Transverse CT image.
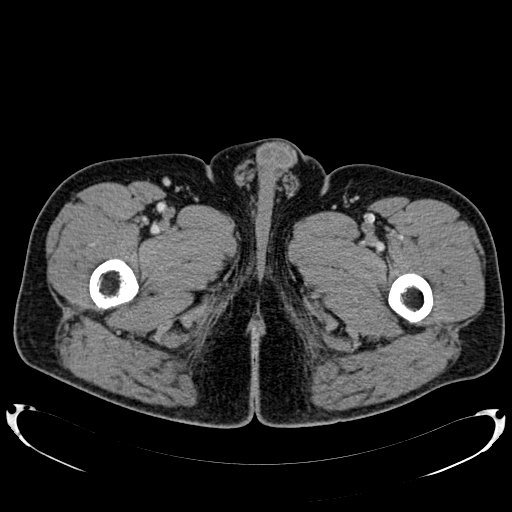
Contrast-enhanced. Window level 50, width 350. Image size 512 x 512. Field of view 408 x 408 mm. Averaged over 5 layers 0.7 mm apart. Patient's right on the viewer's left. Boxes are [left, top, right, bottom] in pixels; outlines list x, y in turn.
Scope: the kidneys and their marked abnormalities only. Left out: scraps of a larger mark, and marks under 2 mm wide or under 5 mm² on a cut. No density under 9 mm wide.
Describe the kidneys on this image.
This slice is about 22 cm below the level of the kidneys and shows no kidney.